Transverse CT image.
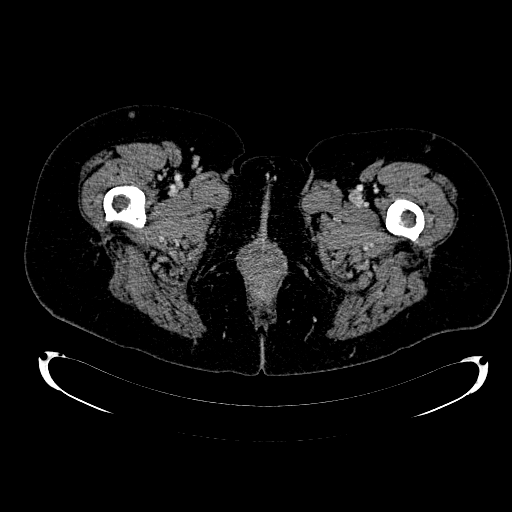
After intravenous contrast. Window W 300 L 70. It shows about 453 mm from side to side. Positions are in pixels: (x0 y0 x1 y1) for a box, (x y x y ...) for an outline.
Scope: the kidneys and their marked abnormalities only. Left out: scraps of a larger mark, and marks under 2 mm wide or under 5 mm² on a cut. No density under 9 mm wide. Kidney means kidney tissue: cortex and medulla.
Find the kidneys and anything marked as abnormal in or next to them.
No kidney is on this slice, which lies roughly 23 cm below the level of the kidneys.